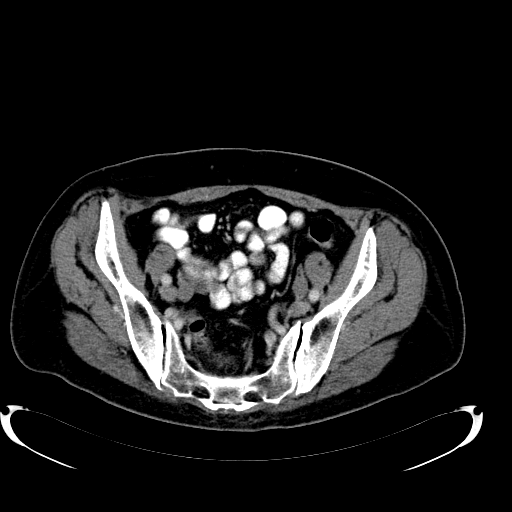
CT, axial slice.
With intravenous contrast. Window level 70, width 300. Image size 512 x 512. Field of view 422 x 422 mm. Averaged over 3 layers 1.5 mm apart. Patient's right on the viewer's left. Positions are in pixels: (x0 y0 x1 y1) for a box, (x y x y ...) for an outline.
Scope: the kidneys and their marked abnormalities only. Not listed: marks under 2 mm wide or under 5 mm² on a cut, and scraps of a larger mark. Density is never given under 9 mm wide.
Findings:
No kidney is on this slice, which lies roughly 11 cm below the level of the kidneys.